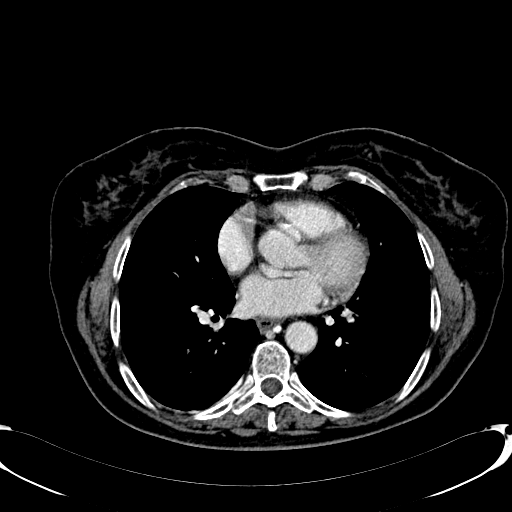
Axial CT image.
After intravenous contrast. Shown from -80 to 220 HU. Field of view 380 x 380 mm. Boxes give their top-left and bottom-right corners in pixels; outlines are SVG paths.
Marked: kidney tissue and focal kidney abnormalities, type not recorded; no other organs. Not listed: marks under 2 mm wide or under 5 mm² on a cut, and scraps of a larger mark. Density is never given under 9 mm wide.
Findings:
No kidney is on this slice, which lies about 11 cm above the level of the kidneys.